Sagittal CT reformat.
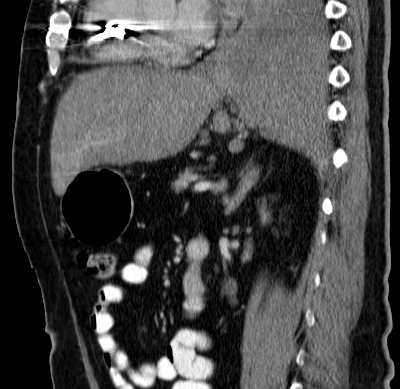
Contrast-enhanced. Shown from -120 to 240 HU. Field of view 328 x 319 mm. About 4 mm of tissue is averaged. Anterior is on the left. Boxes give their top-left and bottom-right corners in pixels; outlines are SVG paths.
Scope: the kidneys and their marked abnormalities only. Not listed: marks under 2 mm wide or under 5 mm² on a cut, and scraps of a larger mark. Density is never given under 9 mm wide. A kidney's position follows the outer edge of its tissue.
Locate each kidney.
On the left, this cut meets only the lesion; it joins the kidney tissue on other slices.
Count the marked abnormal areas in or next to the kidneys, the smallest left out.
One.
- Lesion of the left kidney, at x1=271 y1=228 x2=276 y2=235; only its edge is cut here.